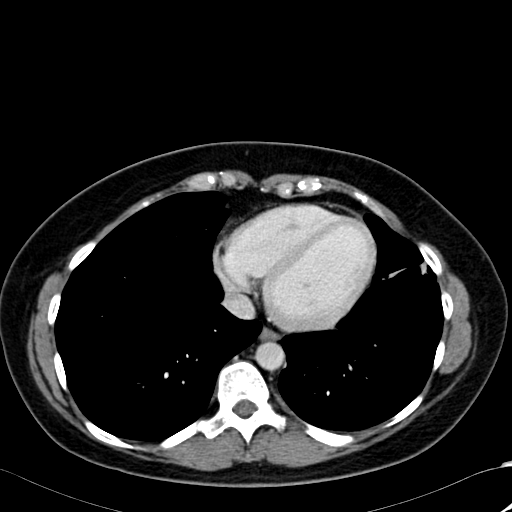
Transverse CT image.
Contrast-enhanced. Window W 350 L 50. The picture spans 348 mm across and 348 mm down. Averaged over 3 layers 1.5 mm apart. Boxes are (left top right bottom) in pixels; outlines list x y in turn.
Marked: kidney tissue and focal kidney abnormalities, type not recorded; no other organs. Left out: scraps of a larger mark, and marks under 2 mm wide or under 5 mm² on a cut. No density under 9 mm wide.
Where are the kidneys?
No kidney is on this slice, which lies about 6 cm above the level of the kidneys.
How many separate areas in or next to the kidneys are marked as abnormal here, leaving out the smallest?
None.